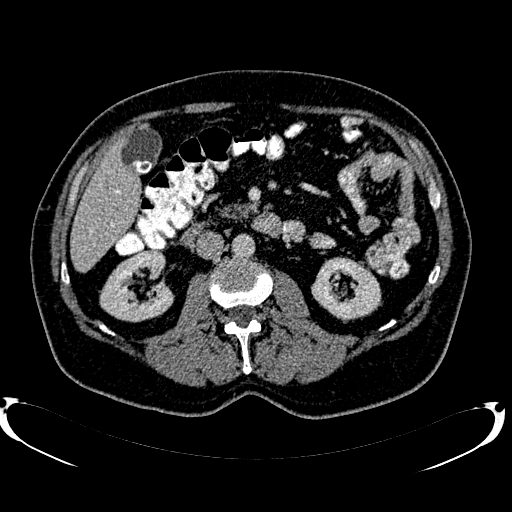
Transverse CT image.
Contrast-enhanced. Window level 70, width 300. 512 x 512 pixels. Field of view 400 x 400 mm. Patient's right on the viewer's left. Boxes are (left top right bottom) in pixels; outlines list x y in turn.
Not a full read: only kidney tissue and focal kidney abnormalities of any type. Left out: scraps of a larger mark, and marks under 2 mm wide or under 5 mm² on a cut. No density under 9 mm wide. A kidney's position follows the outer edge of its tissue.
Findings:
Right kidney tissue: outline (146 250 158 250 156 251 164 253 165 263 162 268 146 268 137 271 133 275 131 282 128 285 127 298 130 302 133 303 144 303 154 296 156 285 159 283 164 283 172 293 172 304 162 314 152 319 141 321 122 320 108 314 102 309 100 302 102 290 106 282 108 281 109 276 120 264 130 259 134 255). Left kidney tissue: outline (334 258 344 258 360 264 375 277 380 287 381 296 377 306 371 313 363 316 360 319 345 320 337 317 316 301 314 297 312 288 317 280 321 269 326 262).
No lesion is recorded in either kidney on this cut.